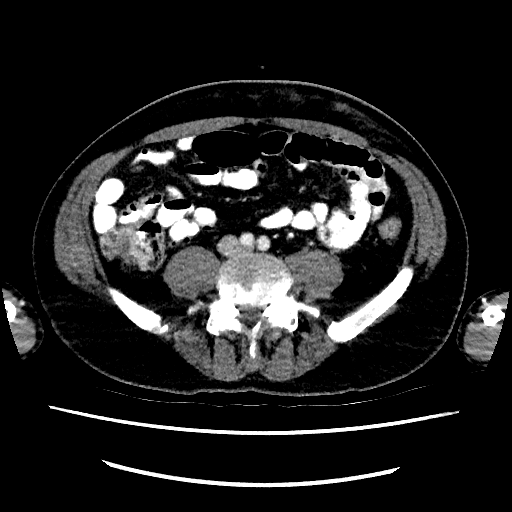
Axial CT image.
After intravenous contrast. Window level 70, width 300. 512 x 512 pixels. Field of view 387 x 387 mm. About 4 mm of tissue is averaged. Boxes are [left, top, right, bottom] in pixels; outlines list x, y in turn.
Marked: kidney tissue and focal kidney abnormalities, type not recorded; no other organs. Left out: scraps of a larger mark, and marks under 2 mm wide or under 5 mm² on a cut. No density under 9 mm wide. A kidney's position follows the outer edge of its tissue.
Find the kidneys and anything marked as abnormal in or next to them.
The slice lies below the level of the kidney, by roughly 4 cm; no kidney tissue is cut.